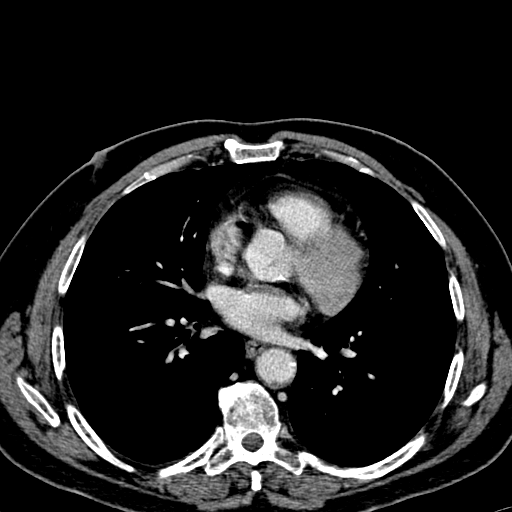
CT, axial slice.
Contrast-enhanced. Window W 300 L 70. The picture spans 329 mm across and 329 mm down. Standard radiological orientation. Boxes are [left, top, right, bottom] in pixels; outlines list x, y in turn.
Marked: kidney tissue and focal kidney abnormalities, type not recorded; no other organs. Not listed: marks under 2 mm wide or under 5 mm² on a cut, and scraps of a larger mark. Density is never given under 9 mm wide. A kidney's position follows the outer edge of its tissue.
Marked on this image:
No kidney is on this slice, which lies roughly 9 cm above the level of the kidneys.